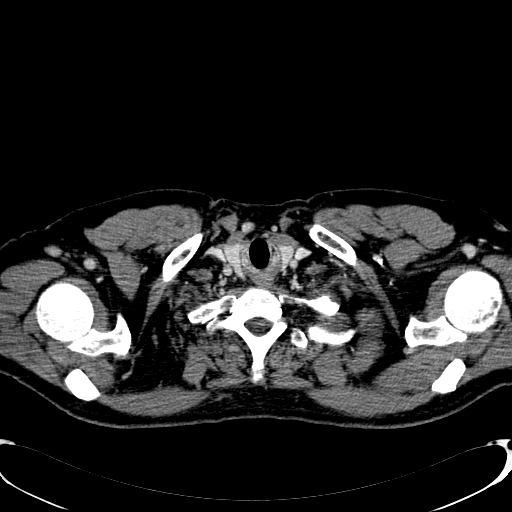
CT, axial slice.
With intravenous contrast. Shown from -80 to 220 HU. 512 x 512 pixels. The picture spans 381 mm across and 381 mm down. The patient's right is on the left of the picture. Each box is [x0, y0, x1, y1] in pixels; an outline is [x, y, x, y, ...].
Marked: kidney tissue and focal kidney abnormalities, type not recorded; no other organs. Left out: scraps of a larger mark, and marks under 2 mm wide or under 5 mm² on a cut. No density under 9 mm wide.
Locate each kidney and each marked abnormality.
The slice lies above the level of the kidneys, by roughly 29 cm; no kidney tissue is cut.